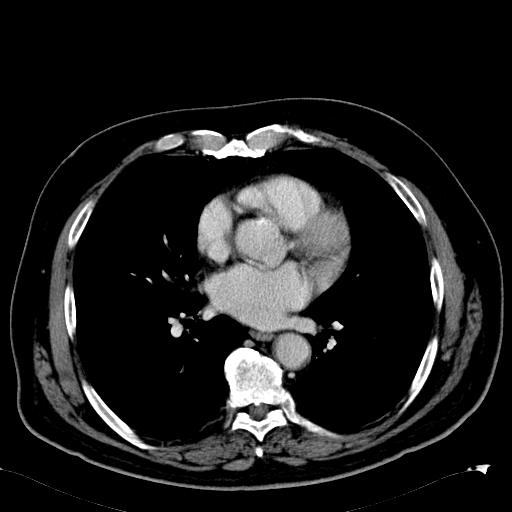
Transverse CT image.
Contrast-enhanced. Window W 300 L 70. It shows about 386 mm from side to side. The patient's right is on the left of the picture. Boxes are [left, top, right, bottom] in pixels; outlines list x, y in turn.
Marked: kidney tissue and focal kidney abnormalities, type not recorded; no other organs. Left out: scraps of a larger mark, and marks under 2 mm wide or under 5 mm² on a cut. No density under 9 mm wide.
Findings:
No kidney is on this slice, which lies about 15 cm above the level of the kidney.